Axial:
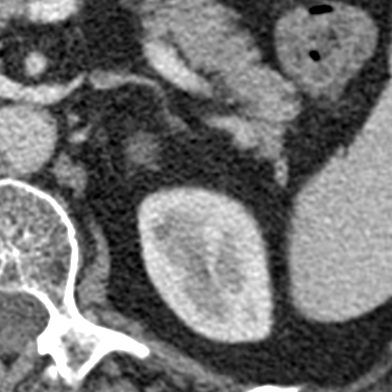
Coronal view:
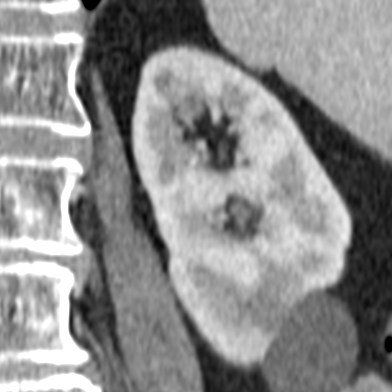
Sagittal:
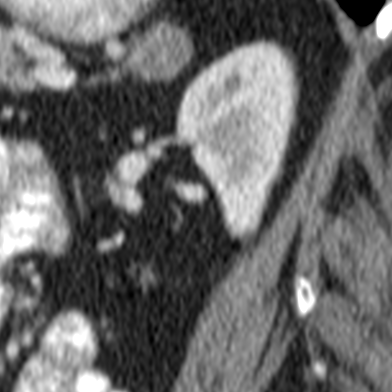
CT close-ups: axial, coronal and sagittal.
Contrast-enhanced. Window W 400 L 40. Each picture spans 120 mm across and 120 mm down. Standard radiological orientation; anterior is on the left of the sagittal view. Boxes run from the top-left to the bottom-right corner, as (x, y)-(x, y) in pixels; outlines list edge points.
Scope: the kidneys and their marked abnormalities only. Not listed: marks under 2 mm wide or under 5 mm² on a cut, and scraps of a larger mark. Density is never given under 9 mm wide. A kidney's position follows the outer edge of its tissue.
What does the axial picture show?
Left kidney tissue: outline (163, 188) (210, 188) (213, 191) (220, 191) (227, 198) (240, 201) (254, 215) (259, 225) (259, 232) (264, 235) (264, 244) (267, 248) (267, 266) (269, 268) (269, 286) (272, 291) (272, 326) (269, 334) (264, 339) (259, 339) (255, 342) (217, 342) (203, 334) (199, 334) (196, 329) (191, 329) (165, 303) (164, 297) (154, 287) (149, 277) (149, 269) (144, 267) (141, 236) (139, 234) (139, 209) (142, 201) (148, 198) (152, 191) (159, 191), at the level of its upper pole.
Focal abnormality of the left kidney, at (155, 225)-(169, 243); smaller than 5 mm in this plane.
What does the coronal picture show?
Left kidney tissue: outline (172, 47) (195, 48) (211, 56) (220, 57) (228, 65) (237, 68) (270, 91) (289, 111) (302, 132) (308, 147) (313, 151) (331, 182) (336, 186) (349, 211) (351, 221) (349, 248) (345, 266) (336, 285) (335, 293) (317, 290) (297, 297) (291, 302) (284, 302) (276, 294) (256, 293) (249, 299) (257, 303) (257, 308) (252, 310) (253, 316) (250, 319) (256, 325) (264, 328) (269, 334) (269, 345) (262, 366) (253, 364) (236, 366) (232, 364) (207, 343) (200, 331) (191, 322) (173, 286) (172, 266) (167, 246) (154, 213) (149, 192) (142, 184) (138, 163) (132, 148) (134, 110) (139, 98) (139, 85) (142, 72) (150, 59) (165, 49).
Focal abnormality of the left kidney, at (155, 76)-(169, 93); smaller than 5 mm in this plane.
Left renal focal abnormality, at (246, 288)-(360, 391); partly outside the picture.
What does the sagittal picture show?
Left kidney tissue: outline (246, 46) (272, 46) (278, 48) (287, 58) (293, 82) (293, 110) (280, 169) (270, 183) (267, 199) (259, 218) (254, 227) (250, 229) (235, 229) (225, 217) (219, 195) (207, 178) (206, 173) (191, 158) (190, 152) (179, 138) (177, 121) (180, 106) (190, 83) (221, 58) (229, 56) (237, 49).
Left renal focal abnormality, at (225, 75)-(242, 92); smaller than 5 mm in this plane.
The focal abnormality at (155, 225)-(169, 243) (axial), (155, 76)-(169, 93) (coronal) and (225, 75)-(242, 92) (sagittal) is one and the same: left kidney, anteromedial upper pole, axial size under 5 mm.